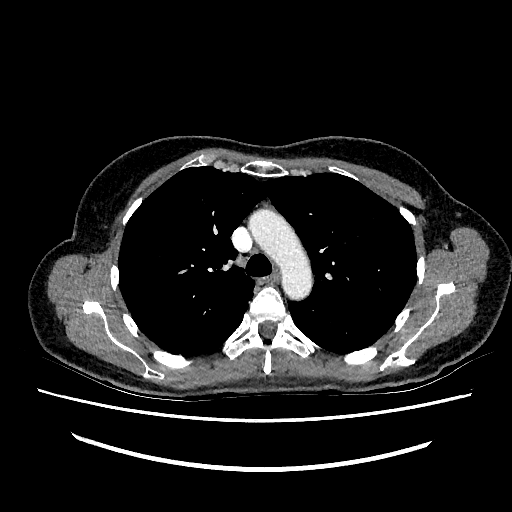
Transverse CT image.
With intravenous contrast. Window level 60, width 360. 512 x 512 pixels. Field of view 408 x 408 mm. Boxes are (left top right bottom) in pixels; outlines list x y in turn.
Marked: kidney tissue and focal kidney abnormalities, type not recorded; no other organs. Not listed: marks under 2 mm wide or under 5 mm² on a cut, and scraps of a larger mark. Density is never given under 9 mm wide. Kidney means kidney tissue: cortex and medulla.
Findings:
This slice is about 18 cm above the level of the kidneys and shows no kidney.